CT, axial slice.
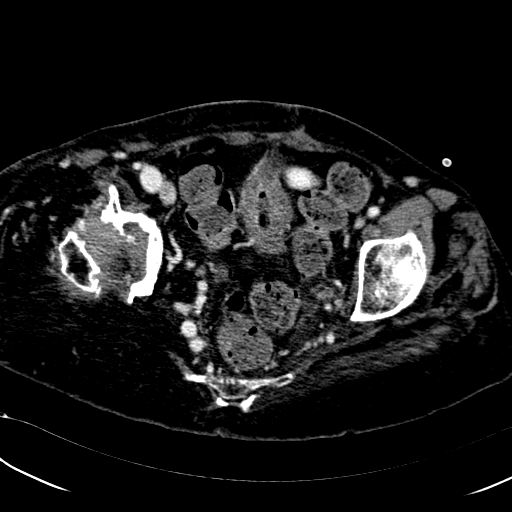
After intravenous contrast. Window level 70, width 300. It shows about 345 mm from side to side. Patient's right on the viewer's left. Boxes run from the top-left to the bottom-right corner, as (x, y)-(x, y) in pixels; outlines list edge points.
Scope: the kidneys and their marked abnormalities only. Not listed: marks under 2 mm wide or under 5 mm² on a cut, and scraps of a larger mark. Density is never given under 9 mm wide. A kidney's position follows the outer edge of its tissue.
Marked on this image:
No kidney is on this slice, which lies roughly 15 cm below the level of the kidney.